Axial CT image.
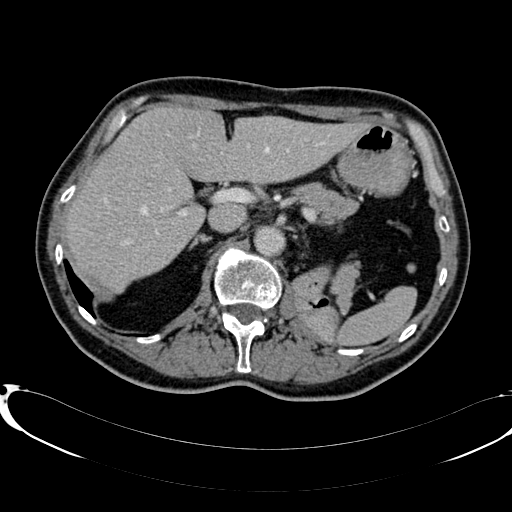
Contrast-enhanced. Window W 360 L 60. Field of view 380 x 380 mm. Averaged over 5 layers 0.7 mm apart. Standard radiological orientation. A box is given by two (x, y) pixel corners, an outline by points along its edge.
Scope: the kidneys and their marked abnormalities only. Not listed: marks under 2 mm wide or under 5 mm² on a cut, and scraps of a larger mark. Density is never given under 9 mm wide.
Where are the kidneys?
This slice is less than 3 cm above the level of the kidney and shows no kidney.
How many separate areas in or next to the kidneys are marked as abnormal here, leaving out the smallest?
None.